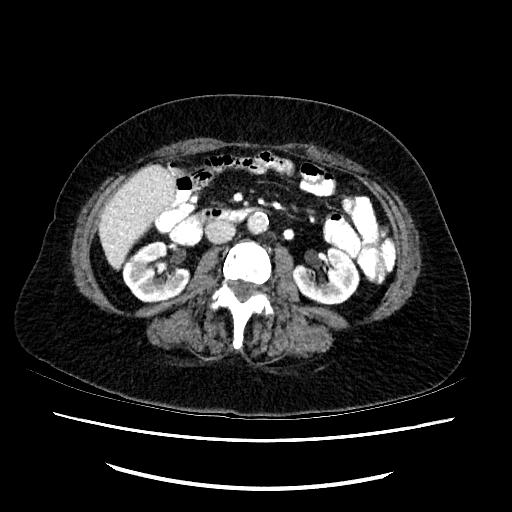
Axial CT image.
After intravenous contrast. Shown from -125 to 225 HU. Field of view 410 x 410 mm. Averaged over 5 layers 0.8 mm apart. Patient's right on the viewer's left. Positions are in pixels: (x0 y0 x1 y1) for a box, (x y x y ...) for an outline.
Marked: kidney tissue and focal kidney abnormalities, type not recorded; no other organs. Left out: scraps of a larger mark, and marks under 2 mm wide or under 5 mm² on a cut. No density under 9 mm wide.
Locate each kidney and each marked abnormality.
The right renal parenchyma is at (121 240 192 304); the slice crosses its interpolar region. The left renal parenchyma is at (292 247 361 306), at the level of its interpolar region.
Right renal focal lesion, at (127 258 132 264); seen only at its margin on this cut.
No focal abnormality is marked in the left kidney on this image.